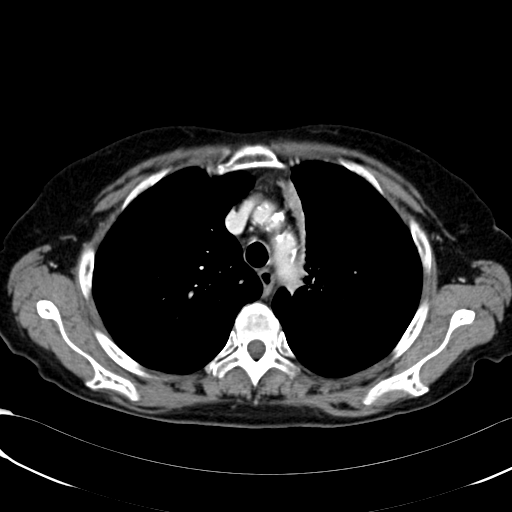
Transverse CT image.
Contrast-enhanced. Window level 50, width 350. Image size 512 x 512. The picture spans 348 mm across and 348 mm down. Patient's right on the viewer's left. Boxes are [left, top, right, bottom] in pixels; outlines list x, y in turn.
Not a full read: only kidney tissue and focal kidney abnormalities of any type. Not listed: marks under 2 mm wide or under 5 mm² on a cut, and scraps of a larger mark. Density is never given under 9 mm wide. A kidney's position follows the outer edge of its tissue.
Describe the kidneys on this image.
The slice lies above the level of the kidneys, by roughly 21 cm; no kidney tissue is cut.